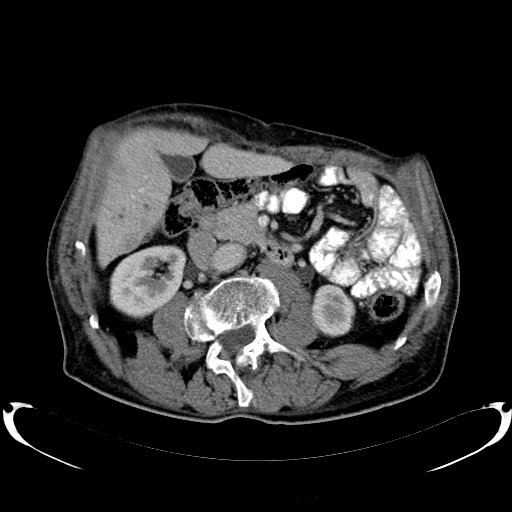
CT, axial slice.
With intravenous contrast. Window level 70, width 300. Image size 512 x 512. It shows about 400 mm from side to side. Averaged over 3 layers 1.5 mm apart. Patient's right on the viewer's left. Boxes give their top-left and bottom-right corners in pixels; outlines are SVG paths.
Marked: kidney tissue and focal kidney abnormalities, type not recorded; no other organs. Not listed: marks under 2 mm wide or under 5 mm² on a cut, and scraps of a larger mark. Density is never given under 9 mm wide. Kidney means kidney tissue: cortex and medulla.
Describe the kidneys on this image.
Right kidney tissue: outline M157 246L178 247L184 252L186 255V265L184 269L182 283L180 284L177 293L170 299V301L167 302L164 306L157 308L151 314L143 317H134L124 314L115 306L113 298L111 297V276L113 275L116 266L124 259H126L128 256L132 255L133 253L145 250L146 248Z. Left kidney tissue: outline M326 284H332L342 289L355 305V317L353 318L351 329L347 333L342 335H336L335 337L333 335L321 333L315 323L314 301L316 292L319 290L320 287Z, at the level of its lower pole.
No focal abnormality is recorded in either kidney on this cut.